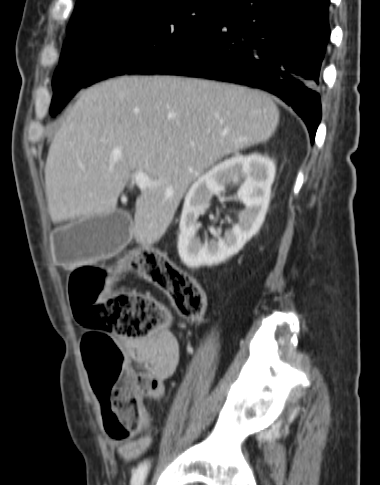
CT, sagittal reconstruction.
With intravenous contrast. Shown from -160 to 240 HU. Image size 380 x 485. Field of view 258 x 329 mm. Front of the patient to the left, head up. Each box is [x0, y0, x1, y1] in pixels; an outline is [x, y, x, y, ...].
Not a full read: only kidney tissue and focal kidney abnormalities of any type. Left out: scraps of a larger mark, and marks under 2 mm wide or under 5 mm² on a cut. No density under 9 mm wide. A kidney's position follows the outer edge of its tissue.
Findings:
Right kidney [176, 152, 278, 270].
No focal abnormality is marked in the right kidney on this image.